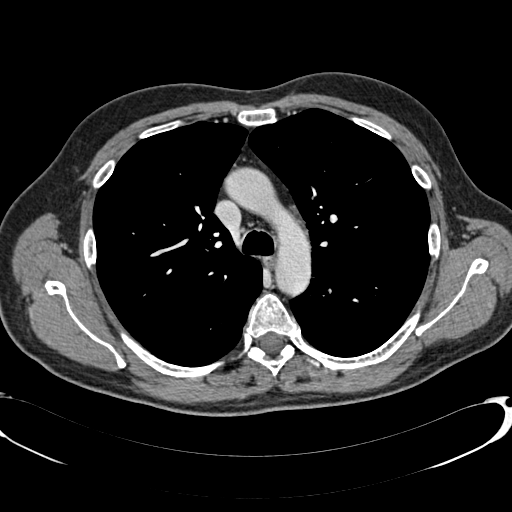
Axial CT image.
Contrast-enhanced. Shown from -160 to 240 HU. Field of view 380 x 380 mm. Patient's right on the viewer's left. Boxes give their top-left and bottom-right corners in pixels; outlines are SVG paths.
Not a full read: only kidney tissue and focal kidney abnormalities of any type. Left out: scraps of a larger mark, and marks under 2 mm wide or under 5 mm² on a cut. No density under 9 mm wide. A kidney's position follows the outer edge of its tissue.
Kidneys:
The slice lies above the level of the kidneys, by about 16 cm; no kidney tissue is cut.